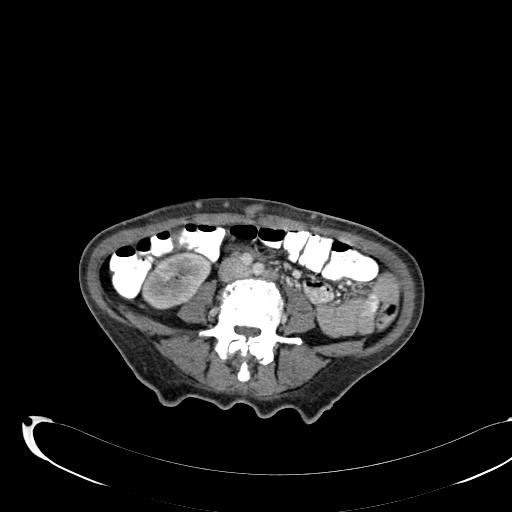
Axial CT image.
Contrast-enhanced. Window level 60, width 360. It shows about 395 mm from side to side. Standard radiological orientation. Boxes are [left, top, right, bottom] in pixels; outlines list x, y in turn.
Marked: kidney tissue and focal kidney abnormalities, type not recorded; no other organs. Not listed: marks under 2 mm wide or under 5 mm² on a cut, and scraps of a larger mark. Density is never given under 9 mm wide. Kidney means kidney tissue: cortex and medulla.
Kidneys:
Right kidney tissue: outline [181, 254, 194, 254, 196, 256, 204, 258, 210, 266, 210, 272, 199, 285, 195, 294, 191, 298, 185, 302, 177, 304, 170, 308, 155, 308, 144, 299, 144, 283, 150, 274, 161, 263, 168, 258, 176, 257], cut through its lower pole. No left kidney on this image.
The right kidney shows no marked focal lesion here.